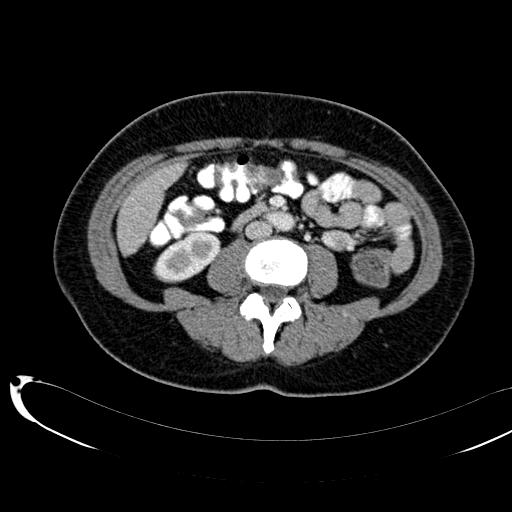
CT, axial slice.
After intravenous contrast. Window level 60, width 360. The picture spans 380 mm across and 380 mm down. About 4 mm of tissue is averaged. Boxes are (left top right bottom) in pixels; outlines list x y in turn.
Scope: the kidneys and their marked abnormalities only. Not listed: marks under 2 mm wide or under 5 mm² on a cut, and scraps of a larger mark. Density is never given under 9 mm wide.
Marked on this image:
Right kidney tissue: outline (203 234 210 235 216 238 219 242 219 251 216 257 205 268 190 278 180 282 162 280 155 274 155 265 164 252 171 246 177 242 185 241 188 237 192 235), cut through its lower pole. The left kidney ends at about this level.
The right kidney shows no marked lesion here.